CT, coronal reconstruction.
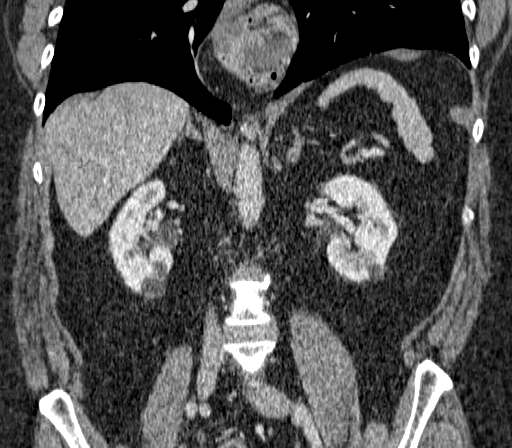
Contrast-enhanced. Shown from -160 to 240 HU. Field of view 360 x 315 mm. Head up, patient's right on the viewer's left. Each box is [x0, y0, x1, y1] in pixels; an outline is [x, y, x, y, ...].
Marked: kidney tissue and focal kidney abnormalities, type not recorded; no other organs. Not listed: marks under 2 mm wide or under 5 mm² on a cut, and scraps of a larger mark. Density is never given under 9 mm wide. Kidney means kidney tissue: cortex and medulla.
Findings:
Right kidney tissue: outline [156, 179, 164, 184, 164, 196, 154, 209, 146, 215, 144, 226, 145, 234, 142, 235, 139, 239, 138, 244, 139, 248, 147, 260, 149, 258, 149, 256, 156, 247, 160, 245, 168, 247, 173, 256, 173, 264, 170, 269, 167, 269, 166, 266, 162, 263, 155, 263, 154, 267, 156, 273, 153, 277, 146, 278, 143, 281, 141, 285, 141, 296, 133, 292, 132, 288, 129, 288, 118, 268, 115, 265, 114, 258, 110, 250, 110, 234, 114, 222, 118, 216, 118, 213, 132, 195, 132, 193, 145, 183, 154, 181]. Left kidney tissue: outline [338, 175, 354, 175, 360, 179, 364, 179, 368, 183, 376, 187, 377, 190, 383, 196, 388, 209, 394, 217, 397, 226, 397, 237, 385, 260, 385, 269, 381, 269, 375, 263, 368, 263, 367, 261, 365, 263, 369, 275, 376, 279, 381, 279, 381, 282, 374, 282, 372, 280, 354, 282, 352, 280, 349, 280, 337, 273, 333, 269, 327, 258, 327, 248, 331, 239, 346, 239, 349, 251, 358, 250, 356, 242, 356, 230, 360, 222, 358, 217, 360, 211, 354, 207, 351, 209, 343, 209, 337, 205, 335, 201, 332, 201, 326, 195, 326, 185, 330, 179, 334, 179].
Focal lesion of the right kidney, medial lower third, 27 mm, at [140, 261, 170, 300]; average density 10 HU, lower than the kidney tissue beside it (about 165 HU). Focal lesion of the left kidney, lateral lower third, 18 mm, at [364, 260, 386, 280]; average density 5 HU, hypodense to the adjacent parenchyma (110 HU).
Impression: two marked focal lesions on this image; the largest, on the right, measures 27 mm.